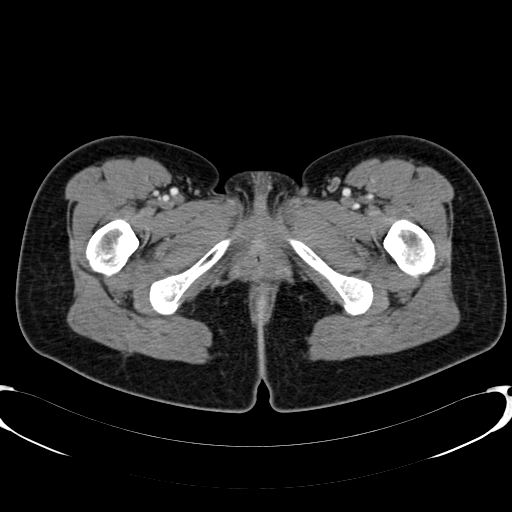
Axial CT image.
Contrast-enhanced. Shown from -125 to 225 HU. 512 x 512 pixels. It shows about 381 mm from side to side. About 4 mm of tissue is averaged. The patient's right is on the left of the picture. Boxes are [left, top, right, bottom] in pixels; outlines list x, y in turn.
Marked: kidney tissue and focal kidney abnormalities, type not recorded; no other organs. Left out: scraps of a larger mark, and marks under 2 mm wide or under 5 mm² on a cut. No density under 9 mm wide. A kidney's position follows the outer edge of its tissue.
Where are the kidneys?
The slice lies below the level of the kidneys, by roughly 20 cm; no kidney tissue is cut.
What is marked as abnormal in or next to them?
None.